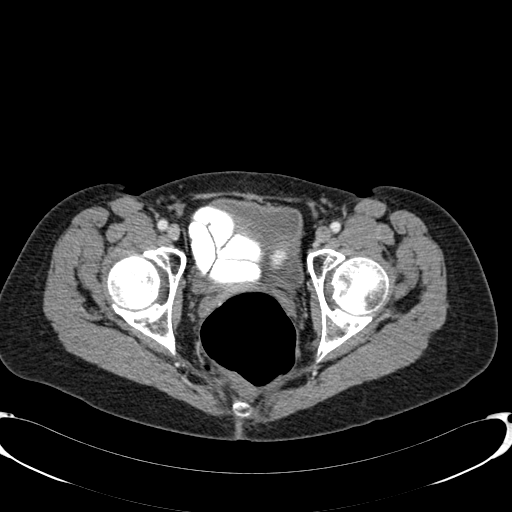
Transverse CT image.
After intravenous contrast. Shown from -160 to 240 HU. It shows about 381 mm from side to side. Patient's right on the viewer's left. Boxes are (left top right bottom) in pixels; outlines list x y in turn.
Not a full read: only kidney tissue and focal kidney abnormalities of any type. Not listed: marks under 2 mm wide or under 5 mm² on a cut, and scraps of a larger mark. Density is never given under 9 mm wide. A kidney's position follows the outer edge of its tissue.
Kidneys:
This slice is roughly 17 cm below the level of the kidneys and shows no kidney.